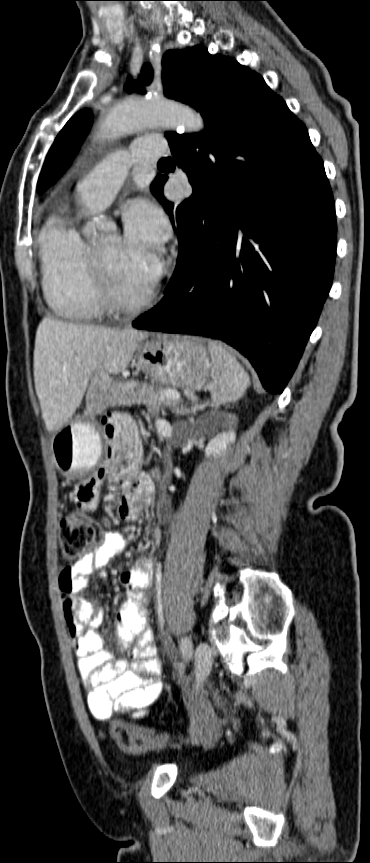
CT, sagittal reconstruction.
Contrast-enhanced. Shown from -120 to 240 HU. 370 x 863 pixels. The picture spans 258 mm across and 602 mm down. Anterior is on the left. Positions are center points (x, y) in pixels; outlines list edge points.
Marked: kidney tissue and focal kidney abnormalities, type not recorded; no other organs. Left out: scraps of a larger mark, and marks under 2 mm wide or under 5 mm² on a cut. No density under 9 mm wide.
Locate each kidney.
Left kidney tissue: outline (222, 430) (232, 430) (234, 432) (234, 438) (227, 445) (227, 447) (219, 452) (218, 451) (209, 452) (207, 449) (208, 444).
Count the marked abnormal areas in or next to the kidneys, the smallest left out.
None.
The left kidney shows no marked focal lesion here.